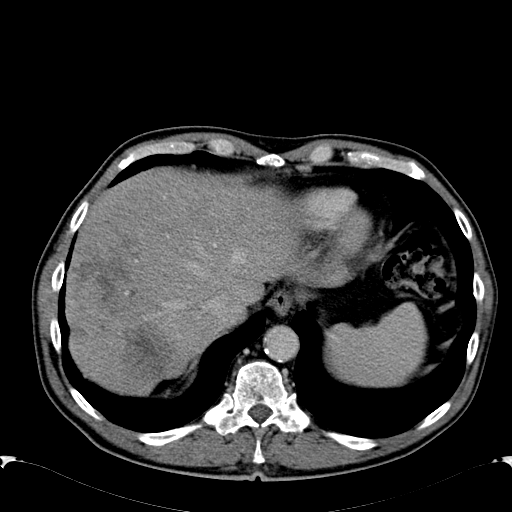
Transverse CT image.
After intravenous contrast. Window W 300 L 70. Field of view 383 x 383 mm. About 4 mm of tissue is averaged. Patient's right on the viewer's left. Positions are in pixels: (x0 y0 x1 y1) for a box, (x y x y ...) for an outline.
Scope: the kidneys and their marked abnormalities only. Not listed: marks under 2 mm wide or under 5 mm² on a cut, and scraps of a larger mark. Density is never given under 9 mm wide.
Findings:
No kidney is on this slice, which lies about 3 cm above the level of the kidneys.